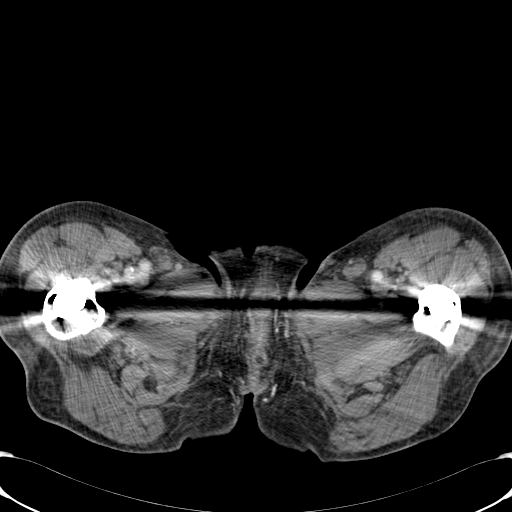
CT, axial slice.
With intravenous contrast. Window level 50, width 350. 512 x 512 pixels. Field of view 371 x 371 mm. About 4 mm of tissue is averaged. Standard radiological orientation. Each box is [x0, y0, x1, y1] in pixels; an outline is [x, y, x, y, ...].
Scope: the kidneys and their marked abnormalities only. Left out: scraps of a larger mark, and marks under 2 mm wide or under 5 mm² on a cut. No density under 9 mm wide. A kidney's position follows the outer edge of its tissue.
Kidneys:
The slice lies below the level of the kidneys, by roughly 23 cm; no kidney tissue is cut.